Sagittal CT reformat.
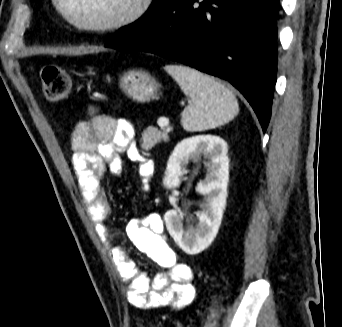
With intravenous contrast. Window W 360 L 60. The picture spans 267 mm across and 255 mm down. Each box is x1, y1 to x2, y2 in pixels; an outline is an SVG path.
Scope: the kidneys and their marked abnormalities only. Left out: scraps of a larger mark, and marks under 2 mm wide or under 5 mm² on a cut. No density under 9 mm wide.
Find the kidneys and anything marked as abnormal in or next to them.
Left kidney tissue: x1=161 y1=133 x2=232 y2=257.
No focal abnormality is marked in the left kidney on this image.